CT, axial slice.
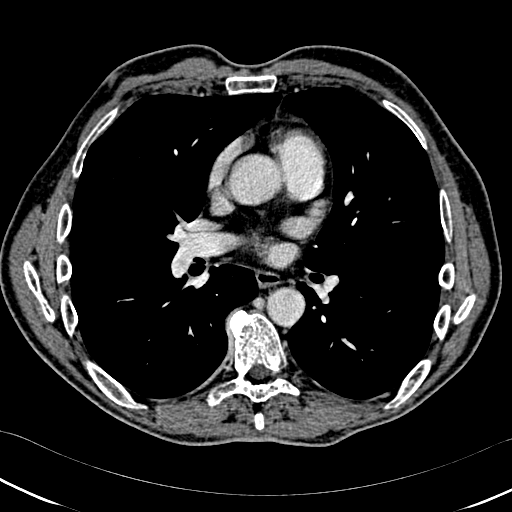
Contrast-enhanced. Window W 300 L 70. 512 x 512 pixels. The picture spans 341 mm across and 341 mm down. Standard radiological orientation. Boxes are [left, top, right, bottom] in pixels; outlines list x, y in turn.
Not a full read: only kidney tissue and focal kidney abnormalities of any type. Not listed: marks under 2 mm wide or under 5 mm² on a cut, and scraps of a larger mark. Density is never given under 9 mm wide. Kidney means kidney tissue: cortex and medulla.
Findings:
No kidney is on this slice, which lies roughly 11 cm above the level of the kidneys.